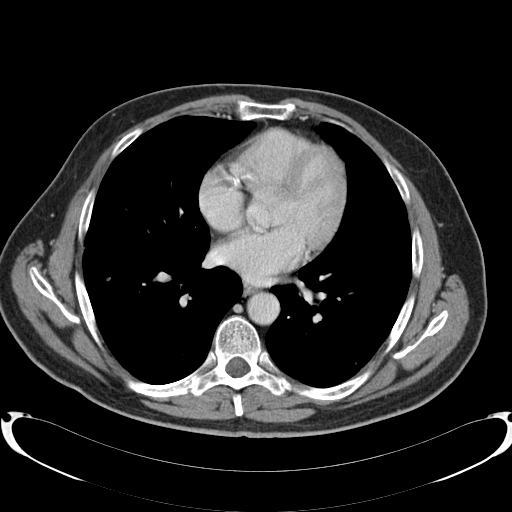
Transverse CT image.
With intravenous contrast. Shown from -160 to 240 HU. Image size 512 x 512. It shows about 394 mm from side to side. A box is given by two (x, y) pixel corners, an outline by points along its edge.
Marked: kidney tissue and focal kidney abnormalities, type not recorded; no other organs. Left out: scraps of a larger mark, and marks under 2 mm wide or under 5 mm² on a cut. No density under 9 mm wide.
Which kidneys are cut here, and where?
No kidney is on this slice, which lies roughly 11 cm above the level of the kidneys.
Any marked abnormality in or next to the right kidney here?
No.
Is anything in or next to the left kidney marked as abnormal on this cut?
No.